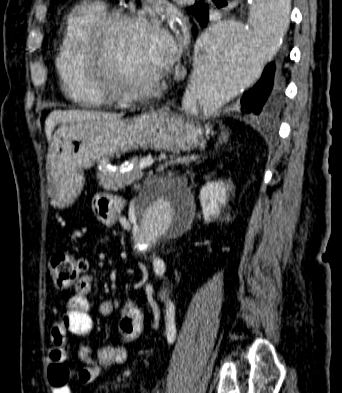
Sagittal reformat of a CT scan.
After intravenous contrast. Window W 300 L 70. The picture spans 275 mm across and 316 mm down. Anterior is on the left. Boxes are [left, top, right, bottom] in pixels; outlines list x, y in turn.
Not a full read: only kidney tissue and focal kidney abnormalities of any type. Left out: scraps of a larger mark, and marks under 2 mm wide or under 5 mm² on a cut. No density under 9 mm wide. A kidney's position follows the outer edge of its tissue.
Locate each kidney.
Left kidney tissue: outline [213, 179, 221, 179, 225, 181, 230, 188, 231, 196, 223, 216, 213, 222, 206, 222, 204, 220, 203, 212, 201, 210, 199, 194, 200, 189, 203, 187, 206, 181, 211, 181].
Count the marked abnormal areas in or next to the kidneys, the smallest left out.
None to list on this cut.